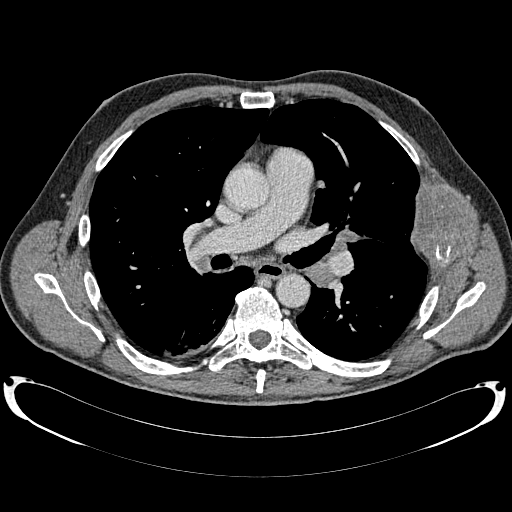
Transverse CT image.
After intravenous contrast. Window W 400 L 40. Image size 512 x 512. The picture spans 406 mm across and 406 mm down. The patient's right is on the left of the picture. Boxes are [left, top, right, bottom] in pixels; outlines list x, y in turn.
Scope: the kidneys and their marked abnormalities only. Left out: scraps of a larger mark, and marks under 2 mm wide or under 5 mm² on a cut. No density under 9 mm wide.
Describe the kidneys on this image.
The slice lies above the level of the kidneys, by roughly 15 cm; no kidney tissue is cut.